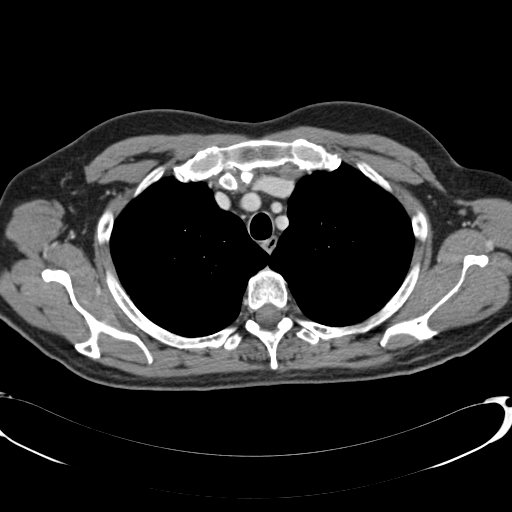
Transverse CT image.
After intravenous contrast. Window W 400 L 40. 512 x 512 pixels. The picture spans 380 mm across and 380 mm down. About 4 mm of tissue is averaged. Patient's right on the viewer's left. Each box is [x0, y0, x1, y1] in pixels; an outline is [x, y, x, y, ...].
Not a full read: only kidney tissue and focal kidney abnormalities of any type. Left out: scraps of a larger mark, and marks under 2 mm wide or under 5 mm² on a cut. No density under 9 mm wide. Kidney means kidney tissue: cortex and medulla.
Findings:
No kidney is on this slice, which lies about 20 cm above the level of the kidneys.